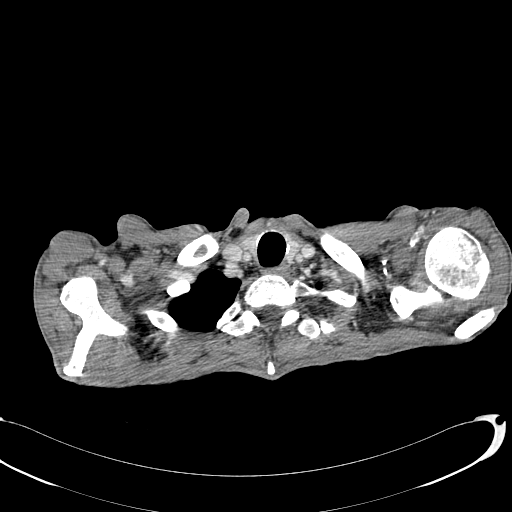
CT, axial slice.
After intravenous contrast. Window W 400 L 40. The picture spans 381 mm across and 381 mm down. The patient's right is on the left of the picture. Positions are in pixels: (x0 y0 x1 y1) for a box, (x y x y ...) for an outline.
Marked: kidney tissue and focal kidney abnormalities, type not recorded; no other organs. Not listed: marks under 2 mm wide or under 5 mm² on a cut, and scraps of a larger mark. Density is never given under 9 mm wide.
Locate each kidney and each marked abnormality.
This slice is about 32 cm above the level of the kidney and shows no kidney.